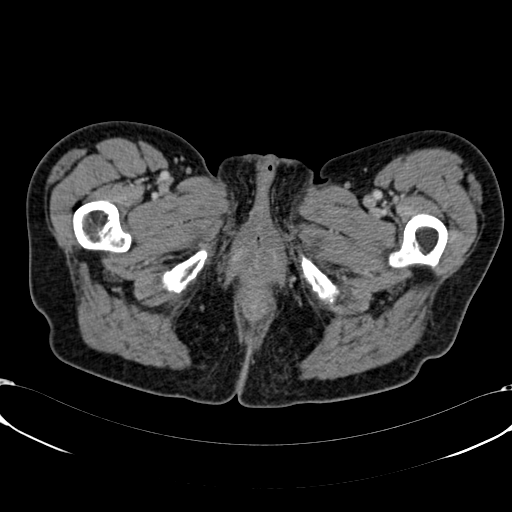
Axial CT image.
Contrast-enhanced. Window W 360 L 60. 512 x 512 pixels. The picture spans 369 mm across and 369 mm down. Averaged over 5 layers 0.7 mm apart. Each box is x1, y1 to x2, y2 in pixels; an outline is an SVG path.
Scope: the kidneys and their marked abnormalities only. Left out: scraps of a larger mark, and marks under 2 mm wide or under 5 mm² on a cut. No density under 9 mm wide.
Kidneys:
The slice lies below the level of the kidneys, by roughly 22 cm; no kidney tissue is cut.